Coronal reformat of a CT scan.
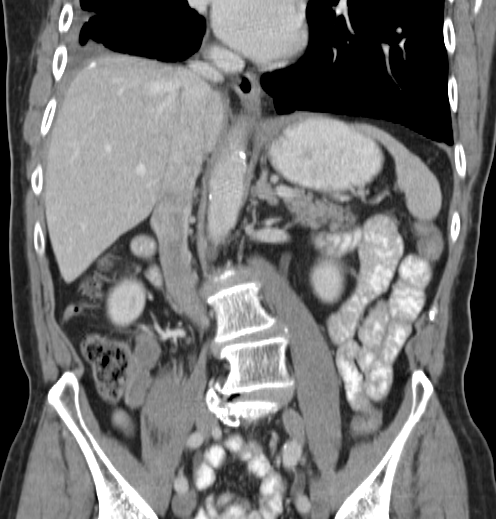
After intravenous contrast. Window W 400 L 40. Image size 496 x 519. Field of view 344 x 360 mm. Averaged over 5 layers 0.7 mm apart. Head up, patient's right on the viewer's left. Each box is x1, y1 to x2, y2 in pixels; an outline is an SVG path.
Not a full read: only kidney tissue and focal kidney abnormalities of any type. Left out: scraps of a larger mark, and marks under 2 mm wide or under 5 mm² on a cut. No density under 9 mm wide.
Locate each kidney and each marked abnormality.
Right kidney tissue: outline M125 281L137 283L142 288L143 310L129 324H114L108 313L110 308V295L121 283Z. Left kidney tissue: outline M323 264H334L341 271L344 277L345 283L339 293V296L332 300L323 298L309 283L315 268Z.
No focal lesion is recorded in either kidney on this cut.